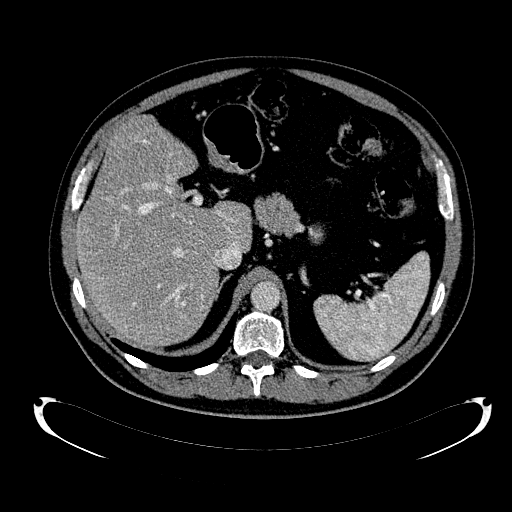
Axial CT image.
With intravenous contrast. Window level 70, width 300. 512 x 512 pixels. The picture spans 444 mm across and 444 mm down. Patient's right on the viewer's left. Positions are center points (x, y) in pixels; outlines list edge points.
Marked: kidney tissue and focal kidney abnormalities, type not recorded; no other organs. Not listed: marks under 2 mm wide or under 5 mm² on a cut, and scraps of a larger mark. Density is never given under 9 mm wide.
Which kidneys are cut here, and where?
No kidney is on this slice, which lies less than 3 cm above the level of the kidneys.
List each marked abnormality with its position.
None.